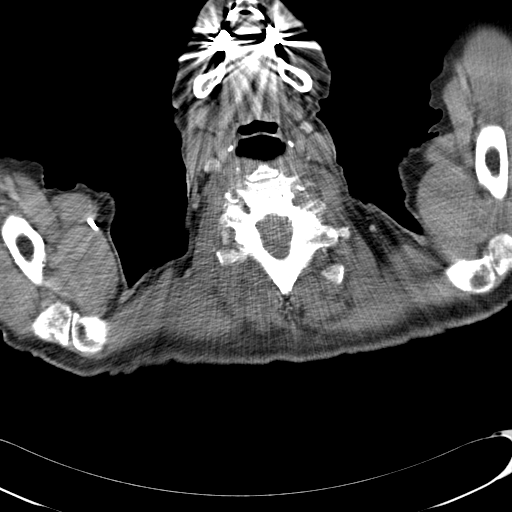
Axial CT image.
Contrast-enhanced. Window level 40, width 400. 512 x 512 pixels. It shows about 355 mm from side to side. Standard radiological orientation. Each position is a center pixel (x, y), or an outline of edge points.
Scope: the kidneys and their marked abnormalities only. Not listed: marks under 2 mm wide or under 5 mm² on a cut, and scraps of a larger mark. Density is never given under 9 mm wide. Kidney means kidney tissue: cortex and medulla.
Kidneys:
This slice is about 28 cm above the level of the kidneys and shows no kidney.